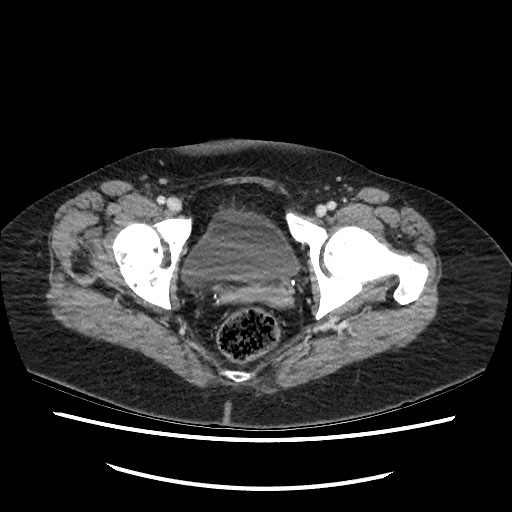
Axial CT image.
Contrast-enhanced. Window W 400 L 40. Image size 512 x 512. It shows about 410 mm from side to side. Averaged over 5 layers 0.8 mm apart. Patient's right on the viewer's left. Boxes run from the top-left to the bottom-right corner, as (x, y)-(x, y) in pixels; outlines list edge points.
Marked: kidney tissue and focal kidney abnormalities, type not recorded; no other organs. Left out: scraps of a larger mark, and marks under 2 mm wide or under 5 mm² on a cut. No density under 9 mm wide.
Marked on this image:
The slice lies below the level of the kidneys, by about 13 cm; no kidney tissue is cut.